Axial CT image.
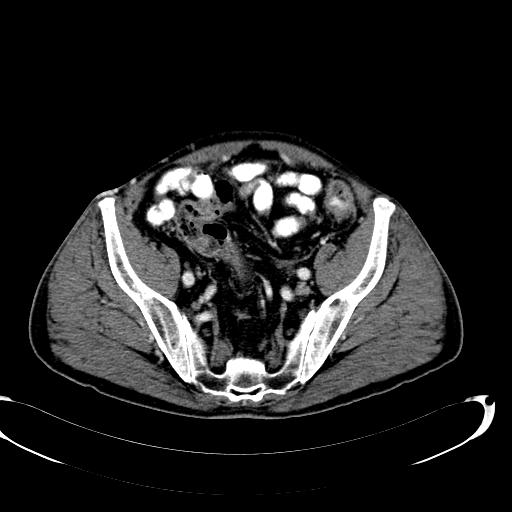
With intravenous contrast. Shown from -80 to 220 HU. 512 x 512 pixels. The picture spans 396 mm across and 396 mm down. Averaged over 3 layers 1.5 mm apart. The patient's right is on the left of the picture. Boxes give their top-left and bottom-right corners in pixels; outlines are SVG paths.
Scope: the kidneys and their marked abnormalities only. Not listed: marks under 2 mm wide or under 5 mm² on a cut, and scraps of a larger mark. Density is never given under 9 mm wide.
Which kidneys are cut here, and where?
The slice lies below the level of the kidney, by about 9 cm; no kidney tissue is cut.
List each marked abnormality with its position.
None.